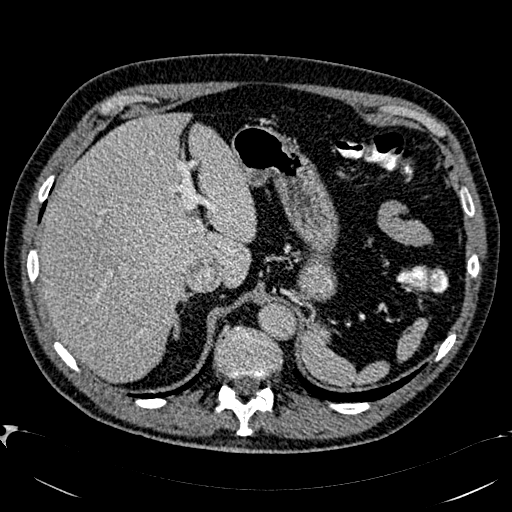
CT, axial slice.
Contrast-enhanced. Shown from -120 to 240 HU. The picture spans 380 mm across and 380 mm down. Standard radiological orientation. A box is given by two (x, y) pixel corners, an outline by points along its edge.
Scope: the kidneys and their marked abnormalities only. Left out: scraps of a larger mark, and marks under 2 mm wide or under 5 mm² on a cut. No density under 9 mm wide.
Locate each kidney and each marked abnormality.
The slice lies above the level of the kidney, by less than 3 cm; no kidney tissue is cut.